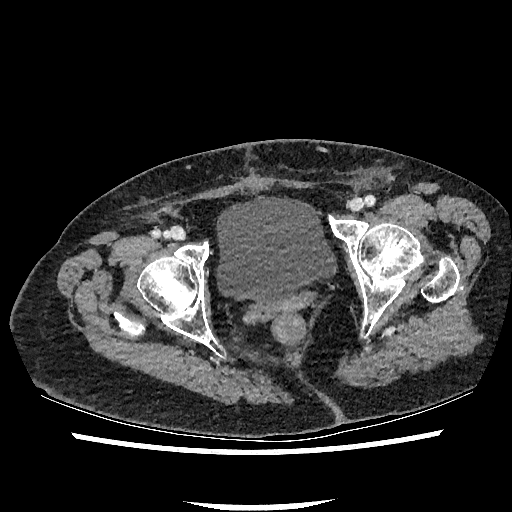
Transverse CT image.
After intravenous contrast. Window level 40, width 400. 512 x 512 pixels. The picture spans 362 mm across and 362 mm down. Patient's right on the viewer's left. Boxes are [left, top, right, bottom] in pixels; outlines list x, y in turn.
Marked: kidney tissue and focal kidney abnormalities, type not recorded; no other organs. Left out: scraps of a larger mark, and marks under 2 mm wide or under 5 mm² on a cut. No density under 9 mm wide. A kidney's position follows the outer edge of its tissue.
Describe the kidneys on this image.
The slice lies below the level of the kidneys, by roughly 15 cm; no kidney tissue is cut.